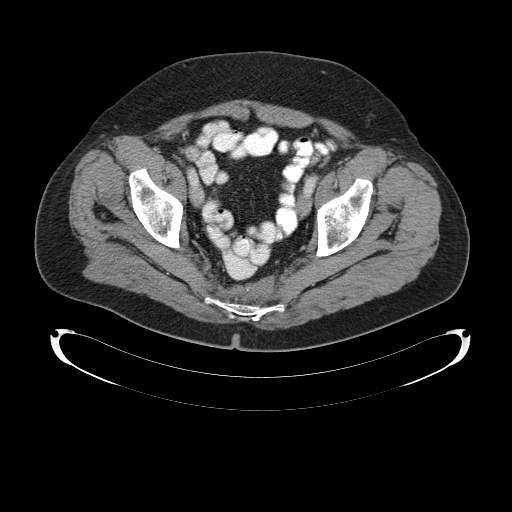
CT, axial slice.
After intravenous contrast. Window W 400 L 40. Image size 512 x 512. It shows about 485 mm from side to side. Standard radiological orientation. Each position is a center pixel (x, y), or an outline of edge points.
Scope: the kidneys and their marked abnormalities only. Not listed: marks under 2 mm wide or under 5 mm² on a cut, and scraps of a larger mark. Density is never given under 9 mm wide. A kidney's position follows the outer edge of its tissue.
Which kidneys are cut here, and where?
This slice is roughly 12 cm below the level of the kidneys and shows no kidney.
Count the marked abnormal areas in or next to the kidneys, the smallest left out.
None.